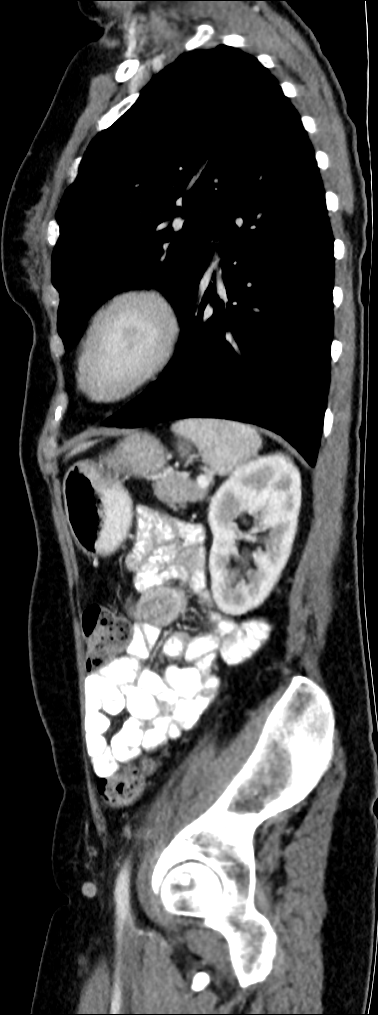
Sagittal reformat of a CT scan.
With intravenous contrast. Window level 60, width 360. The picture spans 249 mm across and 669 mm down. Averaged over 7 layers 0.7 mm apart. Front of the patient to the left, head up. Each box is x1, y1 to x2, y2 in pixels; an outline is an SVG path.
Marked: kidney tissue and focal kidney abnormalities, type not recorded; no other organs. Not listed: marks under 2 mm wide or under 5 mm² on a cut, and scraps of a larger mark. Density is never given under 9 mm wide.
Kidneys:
Left kidney x1=206 y1=450 x2=304 y2=617.
The left kidney shows no marked lesion here.